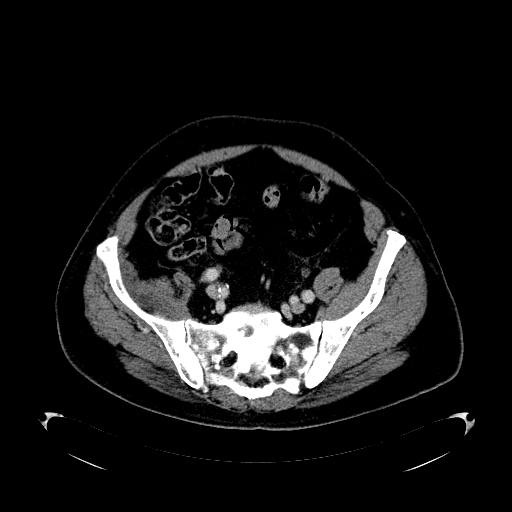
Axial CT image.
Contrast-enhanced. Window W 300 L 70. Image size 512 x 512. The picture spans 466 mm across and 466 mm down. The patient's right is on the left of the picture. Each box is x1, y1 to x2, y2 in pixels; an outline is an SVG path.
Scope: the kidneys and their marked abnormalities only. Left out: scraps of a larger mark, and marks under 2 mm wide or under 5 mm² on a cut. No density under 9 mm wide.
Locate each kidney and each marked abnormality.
This slice is roughly 12 cm below the level of the kidneys and shows no kidney.